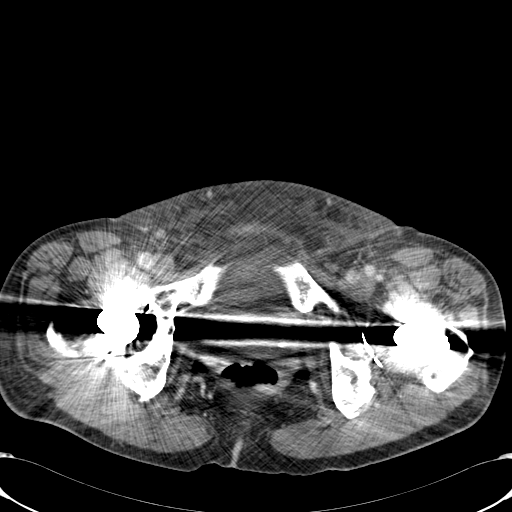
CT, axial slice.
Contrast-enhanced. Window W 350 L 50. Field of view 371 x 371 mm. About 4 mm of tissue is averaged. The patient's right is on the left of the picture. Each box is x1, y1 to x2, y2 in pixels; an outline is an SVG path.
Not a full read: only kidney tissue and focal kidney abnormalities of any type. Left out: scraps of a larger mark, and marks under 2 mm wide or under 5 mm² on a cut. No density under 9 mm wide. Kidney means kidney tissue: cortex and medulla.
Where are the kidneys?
The slice lies below the level of the kidneys, by about 17 cm; no kidney tissue is cut.
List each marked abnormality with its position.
None.